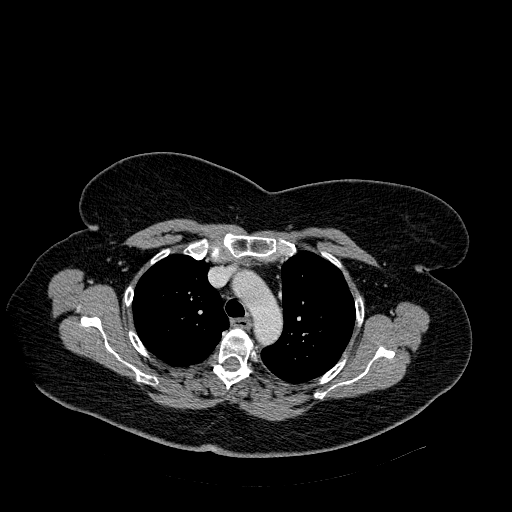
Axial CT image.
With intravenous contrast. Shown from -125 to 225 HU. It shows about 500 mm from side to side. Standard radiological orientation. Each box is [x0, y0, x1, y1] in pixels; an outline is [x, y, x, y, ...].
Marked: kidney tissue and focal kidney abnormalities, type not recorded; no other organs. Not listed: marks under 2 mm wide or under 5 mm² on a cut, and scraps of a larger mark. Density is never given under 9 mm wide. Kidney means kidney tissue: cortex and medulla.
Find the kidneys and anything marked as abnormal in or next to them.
This slice is about 19 cm above the level of the kidneys and shows no kidney.